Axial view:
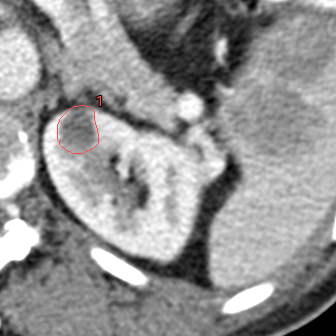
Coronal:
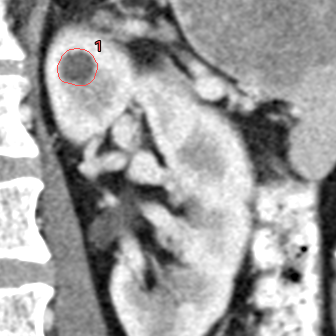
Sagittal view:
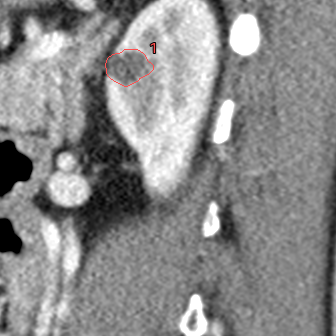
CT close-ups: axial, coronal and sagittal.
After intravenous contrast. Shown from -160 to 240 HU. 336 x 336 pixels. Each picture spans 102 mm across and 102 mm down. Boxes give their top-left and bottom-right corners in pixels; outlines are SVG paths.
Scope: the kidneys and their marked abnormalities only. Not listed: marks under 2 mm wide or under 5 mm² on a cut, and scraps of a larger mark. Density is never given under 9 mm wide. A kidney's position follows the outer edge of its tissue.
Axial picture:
Left kidney tissue: outline M94 110L112 115L121 122L127 123L137 132L168 135L171 139H175L183 149L195 151L201 159V200L199 213L192 224L189 239L180 252L169 262H159L148 257H139L135 253L124 251L116 243H110L90 222L84 221L63 200L60 189L49 174L47 160L43 154V137L47 124L56 114L63 113L64 117L59 125V139L61 144L73 152H83L97 143V134L93 121Z, cut through its upper pole.
1. Focal lesion of the left kidney, anteromedial part, 14 by 13 mm, average density 25 HU, hypodense to the adjacent parenchyma (155 HU).
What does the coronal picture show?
The left renal parenchyma is at x1=41 y1=24 x2=258 y2=335.
1. The left kidney has a focal lesion of 12 by 11 mm, medial upper pole.
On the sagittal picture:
Left kidney tissue: outline M157 0L202 1L214 16V23L217 29V52L219 55L214 65L213 90L207 101L204 120L197 133V140L190 157V163L179 186L168 195H157L146 186L142 176L140 160L118 130L108 110L106 87L107 77H112L124 84H128L152 68L138 52L127 51L122 54L117 52L125 31L134 19L145 7Z.
1. The left kidney has a focal lesion of 14 by 11 mm, anterior part.
The focal lesion at x1=57 y1=105 x2=99 y2=154 (axial), x1=57 y1=48 x2=98 y2=86 (coronal) and x1=105 y1=49 x2=154 y2=87 (sagittal) is one and the same: left kidney, anteromedial upper pole, 12 x 14 x 10 mm (transverse x AP x craniocaudal).